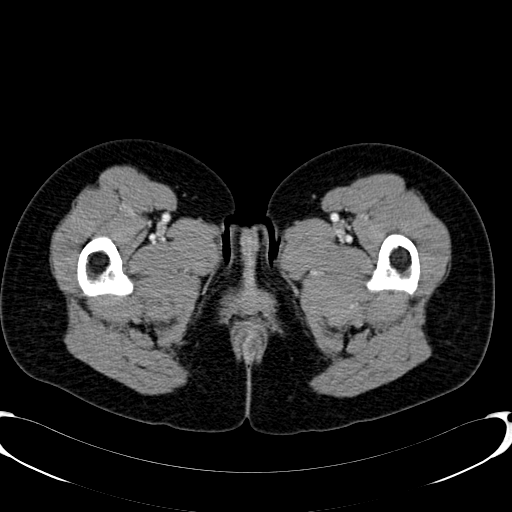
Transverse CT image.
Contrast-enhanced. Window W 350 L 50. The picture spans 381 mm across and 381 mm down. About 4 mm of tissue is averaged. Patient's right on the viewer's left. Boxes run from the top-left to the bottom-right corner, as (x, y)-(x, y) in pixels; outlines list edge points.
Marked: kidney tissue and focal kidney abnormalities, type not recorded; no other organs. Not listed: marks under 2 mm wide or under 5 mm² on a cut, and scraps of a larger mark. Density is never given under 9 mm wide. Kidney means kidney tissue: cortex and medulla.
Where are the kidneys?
This slice is about 25 cm below the level of the kidneys and shows no kidney.
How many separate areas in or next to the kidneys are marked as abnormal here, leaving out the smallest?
None.